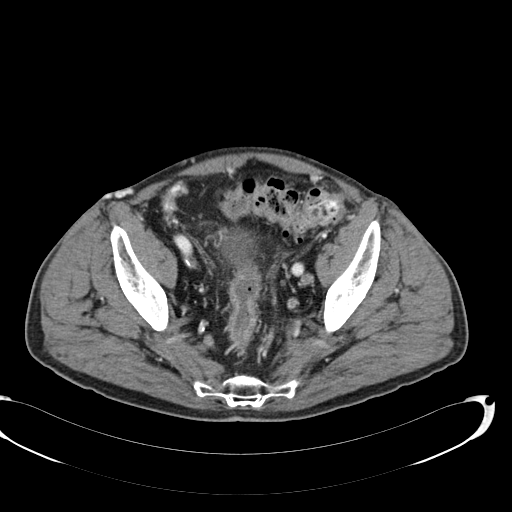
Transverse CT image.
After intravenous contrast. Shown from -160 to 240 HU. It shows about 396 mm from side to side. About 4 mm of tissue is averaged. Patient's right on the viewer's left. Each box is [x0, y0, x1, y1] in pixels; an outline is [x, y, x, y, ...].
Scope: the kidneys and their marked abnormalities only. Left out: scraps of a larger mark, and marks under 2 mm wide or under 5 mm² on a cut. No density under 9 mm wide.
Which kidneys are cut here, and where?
This slice is about 11 cm below the level of the kidney and shows no kidney.
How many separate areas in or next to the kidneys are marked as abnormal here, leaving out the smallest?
None.